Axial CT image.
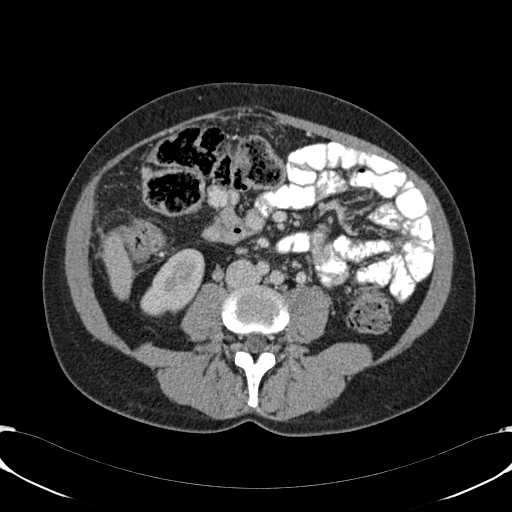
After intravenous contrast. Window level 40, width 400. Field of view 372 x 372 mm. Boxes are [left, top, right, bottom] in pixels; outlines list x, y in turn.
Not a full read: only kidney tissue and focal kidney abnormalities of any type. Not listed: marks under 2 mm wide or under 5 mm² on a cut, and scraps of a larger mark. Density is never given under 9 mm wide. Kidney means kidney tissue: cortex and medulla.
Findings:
The right renal parenchyma is at [138, 247, 207, 319]; the slice crosses its lower pole. The left kidney is not seen on this cut.
No focal abnormality is marked in the right kidney on this image.